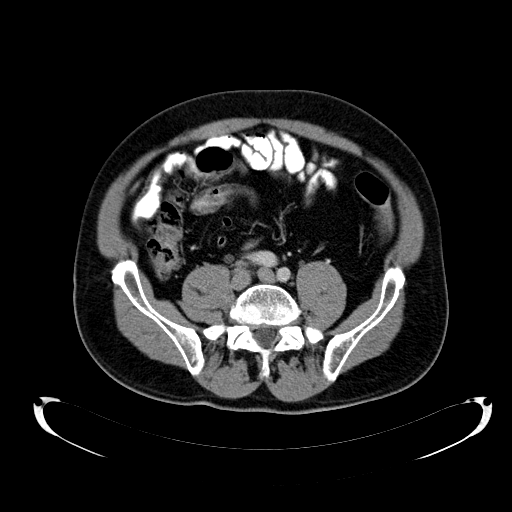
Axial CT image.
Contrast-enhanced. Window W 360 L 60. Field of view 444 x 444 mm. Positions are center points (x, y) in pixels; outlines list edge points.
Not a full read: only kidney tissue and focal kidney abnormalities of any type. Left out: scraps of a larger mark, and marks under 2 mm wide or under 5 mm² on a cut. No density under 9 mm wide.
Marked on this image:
The slice lies below the level of the kidneys, by roughly 4 cm; no kidney tissue is cut.